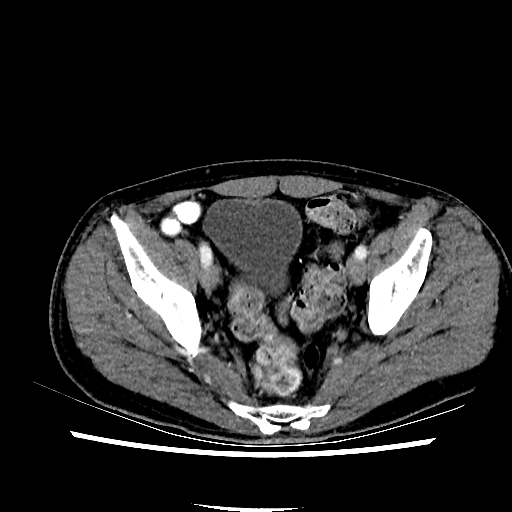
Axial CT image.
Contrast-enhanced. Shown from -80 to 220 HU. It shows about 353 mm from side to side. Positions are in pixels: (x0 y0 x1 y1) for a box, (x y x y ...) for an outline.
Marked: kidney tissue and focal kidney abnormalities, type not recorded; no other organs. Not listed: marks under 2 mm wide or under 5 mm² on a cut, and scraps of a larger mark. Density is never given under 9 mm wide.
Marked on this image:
The slice lies below the level of the kidneys, by roughly 13 cm; no kidney tissue is cut.